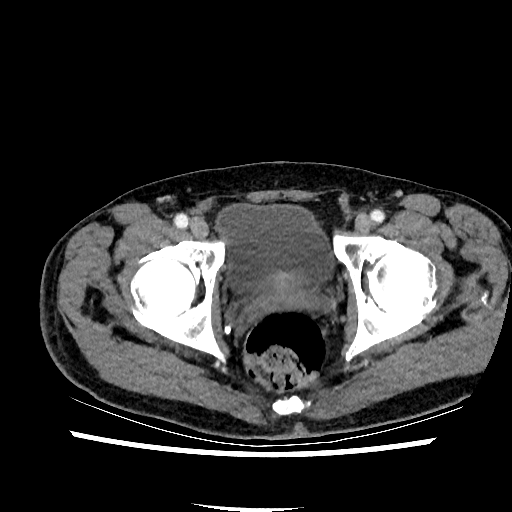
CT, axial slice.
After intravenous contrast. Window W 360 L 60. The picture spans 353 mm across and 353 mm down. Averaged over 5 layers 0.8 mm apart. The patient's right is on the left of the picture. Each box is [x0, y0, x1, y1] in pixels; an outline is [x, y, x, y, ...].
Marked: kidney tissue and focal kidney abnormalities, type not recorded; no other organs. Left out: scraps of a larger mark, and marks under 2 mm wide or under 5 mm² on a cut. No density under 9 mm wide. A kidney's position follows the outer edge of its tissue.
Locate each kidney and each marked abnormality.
No kidney is on this slice, which lies roughly 18 cm below the level of the kidneys.